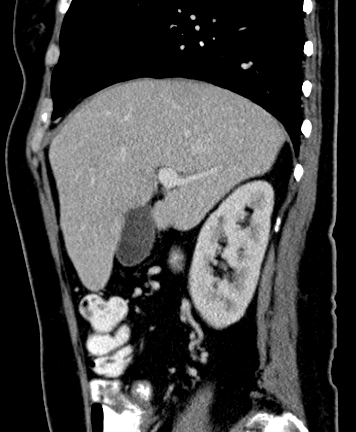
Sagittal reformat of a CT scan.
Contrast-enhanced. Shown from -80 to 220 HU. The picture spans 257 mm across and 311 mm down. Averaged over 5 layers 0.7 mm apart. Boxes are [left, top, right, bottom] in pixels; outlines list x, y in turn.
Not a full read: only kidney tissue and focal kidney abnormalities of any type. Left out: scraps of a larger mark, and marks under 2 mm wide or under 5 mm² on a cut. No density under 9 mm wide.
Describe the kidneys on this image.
Right kidney tissue: [186, 178, 277, 331].
| Finding and side | Description | Size on this cut | Attenuation | Position |
|---|---|---|---|---|
| abnormality, right kidney | smaller than 5 mm in this plane | - | - | [217, 216, 224, 222] |